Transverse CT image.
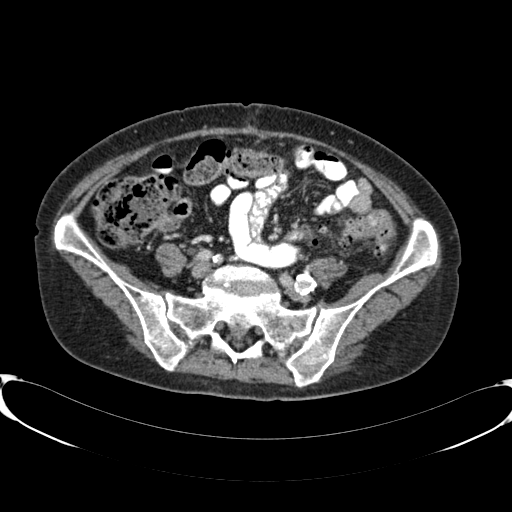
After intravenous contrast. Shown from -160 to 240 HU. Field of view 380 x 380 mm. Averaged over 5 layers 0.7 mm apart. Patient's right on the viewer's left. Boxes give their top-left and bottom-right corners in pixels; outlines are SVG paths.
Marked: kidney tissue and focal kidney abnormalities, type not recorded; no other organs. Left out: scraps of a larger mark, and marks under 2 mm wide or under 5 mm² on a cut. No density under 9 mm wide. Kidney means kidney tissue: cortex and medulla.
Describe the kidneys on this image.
This slice is roughly 3 cm below the level of the kidney and shows no kidney.